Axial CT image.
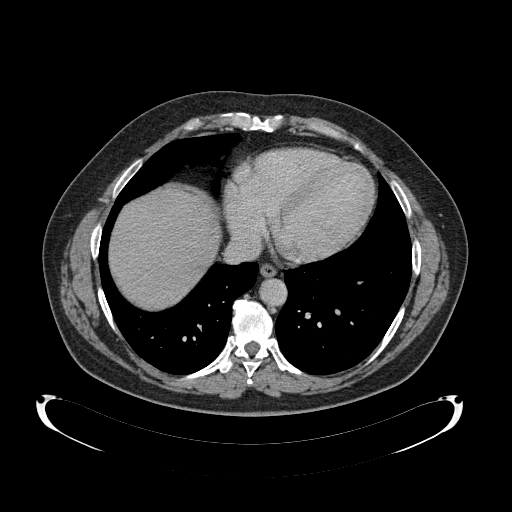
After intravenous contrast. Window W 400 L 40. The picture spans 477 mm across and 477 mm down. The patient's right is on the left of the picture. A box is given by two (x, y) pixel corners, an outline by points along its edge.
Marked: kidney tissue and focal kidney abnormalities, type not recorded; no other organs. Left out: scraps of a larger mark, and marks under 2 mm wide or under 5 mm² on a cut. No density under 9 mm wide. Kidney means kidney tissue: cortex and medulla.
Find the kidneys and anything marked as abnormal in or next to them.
This slice is about 9 cm above the level of the kidneys and shows no kidney.